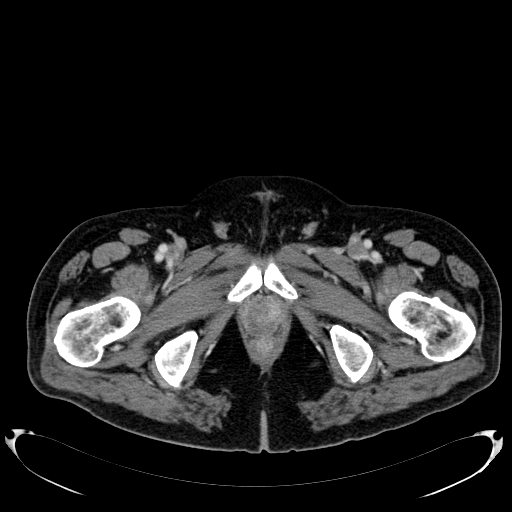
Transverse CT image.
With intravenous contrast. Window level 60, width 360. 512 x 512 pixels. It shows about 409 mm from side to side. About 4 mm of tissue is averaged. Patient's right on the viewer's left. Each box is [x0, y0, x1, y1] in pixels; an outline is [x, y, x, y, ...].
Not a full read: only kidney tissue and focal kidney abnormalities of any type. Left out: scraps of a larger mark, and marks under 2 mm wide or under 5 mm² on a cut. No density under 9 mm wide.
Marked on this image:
This slice is about 22 cm below the level of the kidneys and shows no kidney.